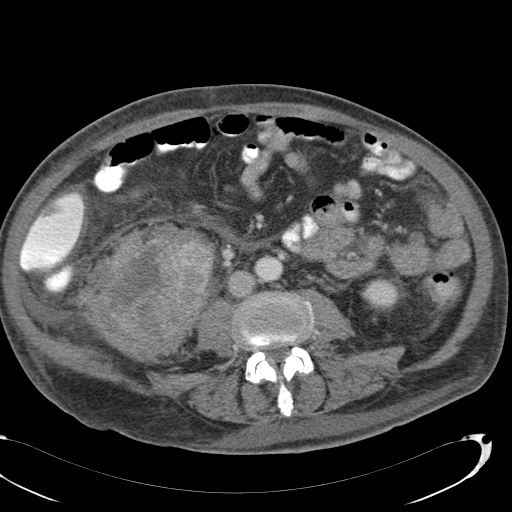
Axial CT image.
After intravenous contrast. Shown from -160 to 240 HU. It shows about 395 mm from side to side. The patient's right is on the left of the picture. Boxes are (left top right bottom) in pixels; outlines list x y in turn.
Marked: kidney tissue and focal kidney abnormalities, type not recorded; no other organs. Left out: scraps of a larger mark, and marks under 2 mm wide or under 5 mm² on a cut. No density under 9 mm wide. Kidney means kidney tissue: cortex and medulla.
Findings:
On the right, this cut meets only the focal abnormality; it joins the kidney tissue on other slices. Left kidney (361 278 400 310), cut through its lower third.
- Focal abnormality of the right kidney, 116 x 101 mm, outline (164 223 190 228 206 234 215 242 217 257 212 272 206 303 202 312 192 327 186 333 171 356 163 357 158 362 143 363 137 361 133 357 115 351 109 345 105 338 90 324 79 309 76 297 88 271 100 260 108 258 111 255 111 250 107 245 109 240 114 237 123 237 131 231 138 231 151 225 160 225); average density 50 HU.
No focal abnormality is recorded in the left kidney on this cut.